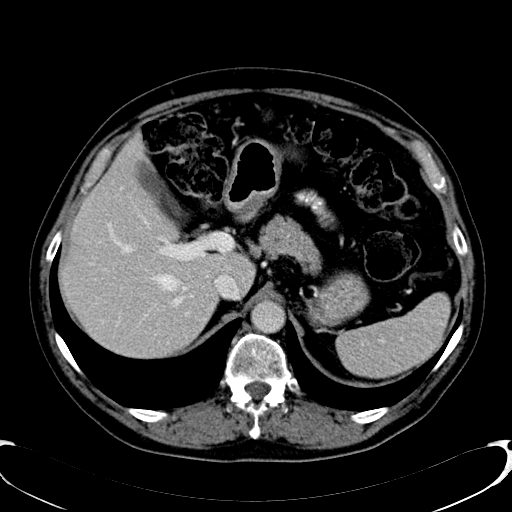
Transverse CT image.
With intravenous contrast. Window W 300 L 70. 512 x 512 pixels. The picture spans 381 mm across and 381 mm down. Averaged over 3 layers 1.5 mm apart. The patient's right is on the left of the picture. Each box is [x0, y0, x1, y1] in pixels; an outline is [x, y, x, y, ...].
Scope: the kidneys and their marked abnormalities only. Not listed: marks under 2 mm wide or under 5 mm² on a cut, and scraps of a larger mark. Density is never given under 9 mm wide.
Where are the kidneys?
This slice is about 3 cm above the level of the kidneys and shows no kidney.
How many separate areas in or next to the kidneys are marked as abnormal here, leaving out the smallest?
None.